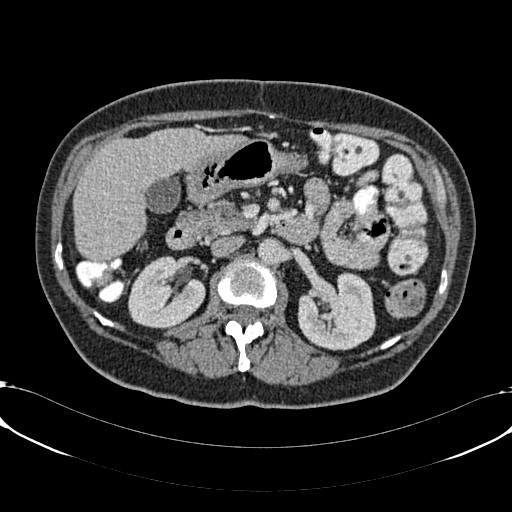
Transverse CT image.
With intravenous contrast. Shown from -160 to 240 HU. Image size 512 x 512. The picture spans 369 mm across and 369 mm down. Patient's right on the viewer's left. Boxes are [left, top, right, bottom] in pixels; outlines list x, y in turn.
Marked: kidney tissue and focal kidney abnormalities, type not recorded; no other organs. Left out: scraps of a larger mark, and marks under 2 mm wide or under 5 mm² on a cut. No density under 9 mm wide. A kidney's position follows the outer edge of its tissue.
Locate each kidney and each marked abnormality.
Right kidney tissue: outline [169, 256, 175, 259, 177, 263, 177, 270, 172, 277, 162, 280, 158, 284, 159, 286, 170, 285, 172, 288, 171, 297, 165, 305, 167, 306, 177, 297, 180, 296, 182, 294, 184, 286, 190, 280, 200, 281, 205, 287, 206, 296, 203, 303, 197, 310, 190, 317, 177, 325, 164, 329, 156, 329, 139, 325, 132, 320, 129, 314, 128, 297, 131, 291, 131, 287, 134, 281, 150, 263, 160, 258], cut through its mid portion. Left kidney tissue: outline [343, 273, 350, 273, 360, 277, 369, 286, 373, 297, 373, 310, 375, 315, 376, 327, 373, 336, 367, 341, 363, 342, 361, 345, 351, 350, 334, 351, 317, 346, 303, 334, 298, 322, 299, 299, 301, 296, 306, 295, 309, 296, 315, 302, 318, 307, 318, 317, 326, 324, 327, 330, 329, 332, 331, 332, 335, 327, 334, 302, 338, 294, 338, 277]; the slice crosses its mid portion.
No abnormality is recorded in either kidney on this cut.